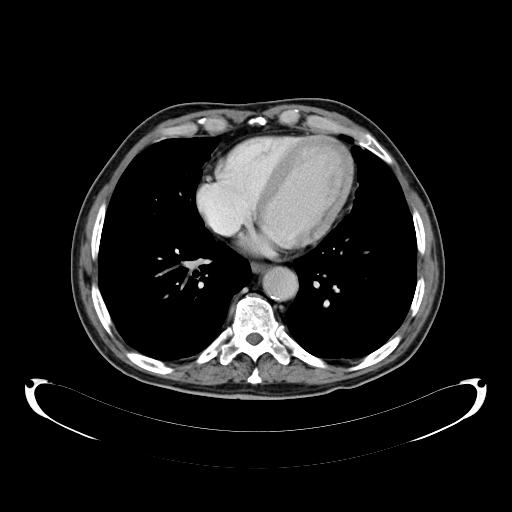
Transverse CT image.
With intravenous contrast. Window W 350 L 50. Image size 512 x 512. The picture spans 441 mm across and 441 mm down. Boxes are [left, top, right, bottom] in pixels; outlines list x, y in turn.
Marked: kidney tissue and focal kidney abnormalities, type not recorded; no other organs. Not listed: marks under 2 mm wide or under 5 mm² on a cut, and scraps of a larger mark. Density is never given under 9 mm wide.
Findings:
This slice is about 8 cm above the level of the kidneys and shows no kidney.